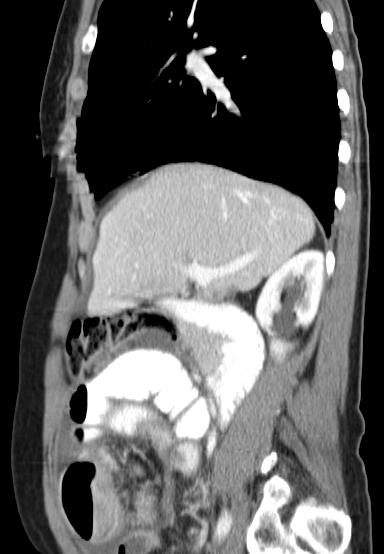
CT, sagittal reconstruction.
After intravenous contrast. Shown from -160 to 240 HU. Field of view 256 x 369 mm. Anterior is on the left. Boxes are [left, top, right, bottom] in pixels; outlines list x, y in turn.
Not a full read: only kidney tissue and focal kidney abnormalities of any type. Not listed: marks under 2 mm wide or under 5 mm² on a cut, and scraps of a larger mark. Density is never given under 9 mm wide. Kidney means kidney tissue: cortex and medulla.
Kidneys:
Right kidney tissue: in two parts, outline [305, 250, 316, 250, 322, 253, 324, 260, 322, 291, 319, 299, 317, 312, 308, 326, 303, 327, 298, 319, 296, 310, 304, 286, 302, 284, 295, 284, 293, 288, 287, 288, 281, 293, 282, 304, 274, 312, 273, 324, 271, 327, 262, 326, 257, 318, 256, 307, 263, 289, 271, 277, 292, 259] and outline [272, 340, 286, 342, 291, 345, 292, 348, 284, 357, 277, 358, 275, 357, 271, 347, 272, 344, 271, 341].
No focal abnormality is marked in the right kidney on this image.